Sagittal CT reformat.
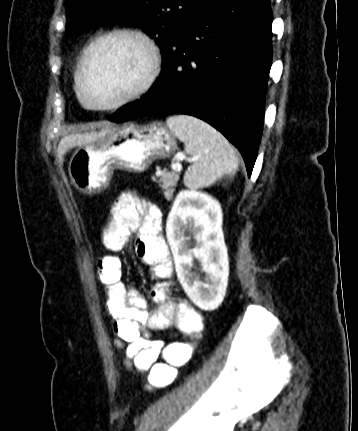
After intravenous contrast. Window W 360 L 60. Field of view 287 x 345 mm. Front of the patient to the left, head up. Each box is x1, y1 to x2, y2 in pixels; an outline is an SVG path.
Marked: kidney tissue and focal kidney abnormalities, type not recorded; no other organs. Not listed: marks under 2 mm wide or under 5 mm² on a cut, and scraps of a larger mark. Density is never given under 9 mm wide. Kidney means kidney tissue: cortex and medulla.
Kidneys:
Left kidney x1=164 y1=188 x2=231 y2=313.
No focal lesion is recorded in the left kidney on this cut.